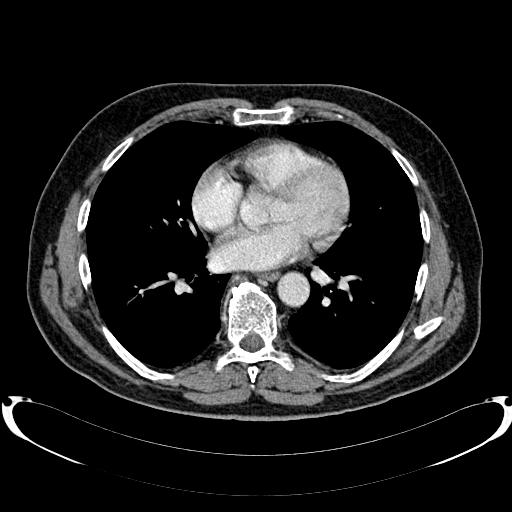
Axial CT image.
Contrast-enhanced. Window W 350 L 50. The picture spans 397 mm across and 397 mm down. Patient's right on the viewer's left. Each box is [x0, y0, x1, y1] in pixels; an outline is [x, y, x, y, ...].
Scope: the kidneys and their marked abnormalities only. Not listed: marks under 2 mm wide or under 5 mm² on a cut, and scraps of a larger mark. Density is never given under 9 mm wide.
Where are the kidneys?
The slice lies above the level of the kidneys, by about 12 cm; no kidney tissue is cut.
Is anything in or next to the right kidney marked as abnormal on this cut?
No.
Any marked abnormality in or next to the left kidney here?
No.